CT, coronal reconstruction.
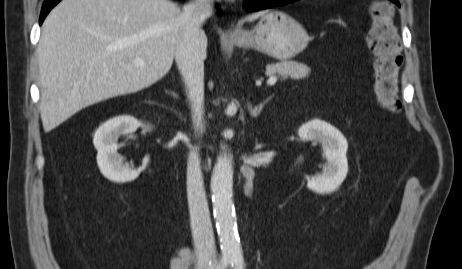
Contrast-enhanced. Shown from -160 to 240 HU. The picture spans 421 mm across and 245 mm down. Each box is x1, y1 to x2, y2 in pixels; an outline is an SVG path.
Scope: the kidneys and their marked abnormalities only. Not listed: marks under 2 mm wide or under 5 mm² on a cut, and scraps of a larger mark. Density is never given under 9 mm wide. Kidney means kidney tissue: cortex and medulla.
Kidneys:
The right renal parenchyma is at x1=91 y1=113 x2=153 y2=185. Left kidney tissue: x1=297 y1=117 x2=350 y2=195.
No lesion is recorded in either kidney on this cut.